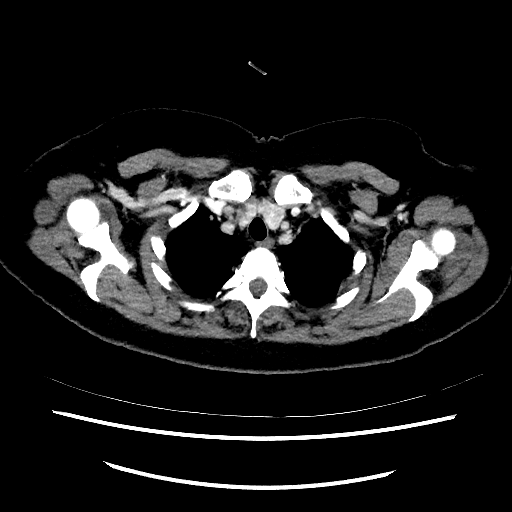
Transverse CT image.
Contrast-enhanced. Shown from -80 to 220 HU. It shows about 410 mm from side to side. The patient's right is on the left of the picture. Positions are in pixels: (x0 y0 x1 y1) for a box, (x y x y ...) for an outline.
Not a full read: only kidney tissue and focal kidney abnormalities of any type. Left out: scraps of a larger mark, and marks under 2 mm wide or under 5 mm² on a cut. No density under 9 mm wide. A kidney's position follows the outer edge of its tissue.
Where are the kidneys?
No kidney is on this slice, which lies about 22 cm above the level of the kidneys.
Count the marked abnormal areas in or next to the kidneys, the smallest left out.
None.